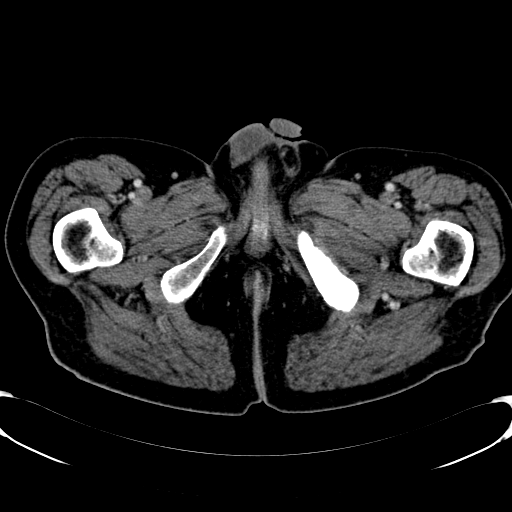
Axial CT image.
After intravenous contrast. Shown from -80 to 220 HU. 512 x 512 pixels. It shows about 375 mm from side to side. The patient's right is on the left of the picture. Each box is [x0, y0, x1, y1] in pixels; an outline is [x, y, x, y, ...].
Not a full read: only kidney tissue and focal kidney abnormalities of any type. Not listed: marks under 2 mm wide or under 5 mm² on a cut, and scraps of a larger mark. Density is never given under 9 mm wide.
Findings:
No kidney is on this slice, which lies roughly 24 cm below the level of the kidneys.